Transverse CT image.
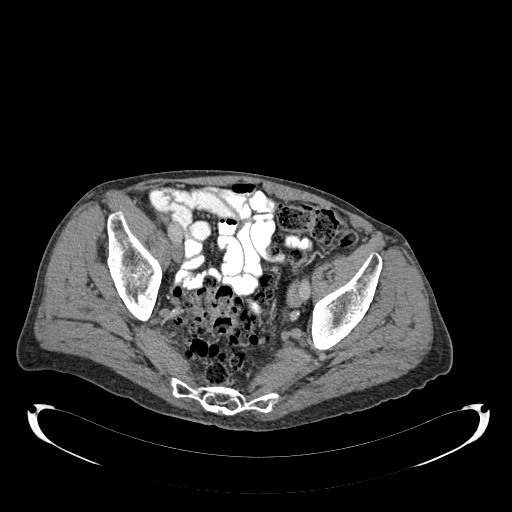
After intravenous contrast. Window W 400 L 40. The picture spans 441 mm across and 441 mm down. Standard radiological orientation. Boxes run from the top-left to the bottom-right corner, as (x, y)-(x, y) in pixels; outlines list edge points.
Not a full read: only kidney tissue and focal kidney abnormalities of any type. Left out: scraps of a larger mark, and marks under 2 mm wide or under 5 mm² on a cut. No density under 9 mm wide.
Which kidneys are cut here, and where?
The slice lies below the level of the kidneys, by about 8 cm; no kidney tissue is cut.
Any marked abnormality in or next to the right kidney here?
No.
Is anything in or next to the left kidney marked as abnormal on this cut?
No.